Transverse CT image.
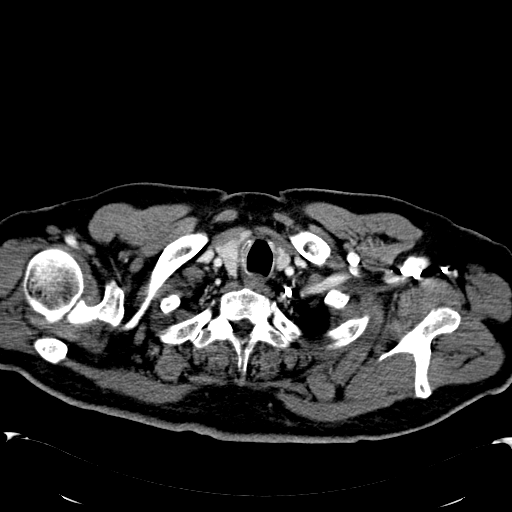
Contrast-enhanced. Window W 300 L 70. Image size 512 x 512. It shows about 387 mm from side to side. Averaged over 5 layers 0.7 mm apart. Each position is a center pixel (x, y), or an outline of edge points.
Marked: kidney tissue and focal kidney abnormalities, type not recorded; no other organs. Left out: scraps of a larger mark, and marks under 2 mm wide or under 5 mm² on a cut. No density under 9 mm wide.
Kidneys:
The slice lies above the level of the kidneys, by about 25 cm; no kidney tissue is cut.